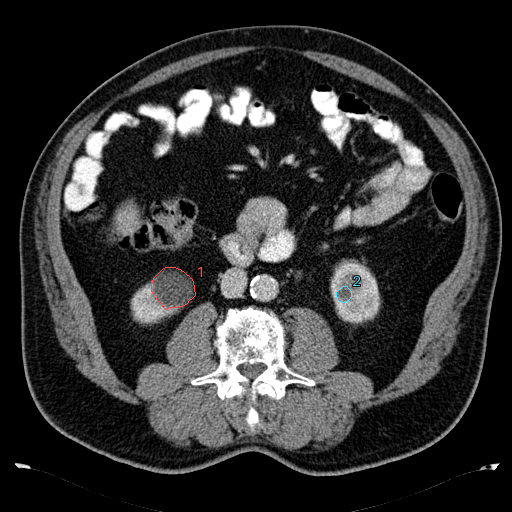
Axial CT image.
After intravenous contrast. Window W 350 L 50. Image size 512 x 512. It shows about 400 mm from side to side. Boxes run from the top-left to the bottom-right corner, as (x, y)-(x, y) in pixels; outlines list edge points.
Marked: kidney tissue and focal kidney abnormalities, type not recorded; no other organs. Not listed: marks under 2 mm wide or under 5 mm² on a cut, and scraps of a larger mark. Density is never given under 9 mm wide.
Right kidney tissue: outline (150, 280) (153, 280) (154, 282) (153, 291) (155, 295) (165, 307) (166, 308) (169, 306) (175, 306) (174, 308) (175, 309) (181, 308) (165, 316) (163, 319) (157, 321) (156, 323) (142, 323) (141, 321) (137, 320) (136, 317) (134, 316) (132, 302) (134, 296) (140, 291) (142, 286); the slice crosses its lower pole. Left kidney tissue: outline (346, 261) (355, 261) (359, 264) (366, 266) (374, 275) (376, 282) (378, 283) (381, 304) (379, 312) (374, 319) (368, 320) (365, 323) (353, 324) (343, 320) (339, 316) (337, 308) (335, 307) (334, 299) (332, 296) (332, 290) (330, 289) (330, 285) (332, 284) (335, 269) (340, 264); the slice crosses its lower pole.
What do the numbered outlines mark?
1. The right kidney has a lesion of 3.3 x 3.1 cm, anteromedial part, attenuation near 5 HU, near water density.
2. 1.1 x 1.0 cm lesion of the left kidney, medial part, about 20 HU inside, near water density, darker than the nearby kidney tissue (about 90 HU).